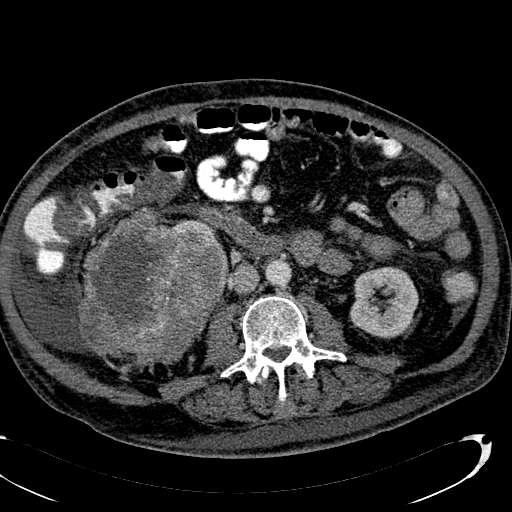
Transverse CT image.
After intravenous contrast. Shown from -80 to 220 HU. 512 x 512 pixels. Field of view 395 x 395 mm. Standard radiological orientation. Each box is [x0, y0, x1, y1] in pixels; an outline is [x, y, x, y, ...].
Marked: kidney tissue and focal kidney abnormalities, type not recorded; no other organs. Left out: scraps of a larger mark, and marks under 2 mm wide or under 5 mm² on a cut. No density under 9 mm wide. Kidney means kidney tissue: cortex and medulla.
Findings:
Right kidney tissue: in two parts, outline [101, 356, 109, 358, 125, 359, 139, 367, 134, 369, 134, 373, 118, 373, 112, 370, 103, 361] and outline [218, 297, 220, 297, 220, 300, 218, 303, 216, 312, 205, 333, 202, 338, 195, 345, 190, 346, 192, 340, 206, 321, 206, 319, 214, 307]. Left kidney tissue: outline [385, 267, 398, 268, 399, 270, 406, 272, 410, 276, 413, 284, 415, 285, 417, 293, 419, 294, 419, 303, 417, 304, 416, 310, 413, 313, 410, 325, 399, 336, 390, 338, 373, 336, 372, 334, 363, 331, 362, 329, 356, 327, 354, 322, 351, 320, 350, 316, 351, 306, 353, 305, 355, 300, 354, 288, 356, 279, 363, 273, 379, 270, 380, 268], at the level of its lower pole.
| Finding | Site and notes | Size | Density | Location |
|---|---|---|---|---|
| focal abnormality, right kidney | - | 129 x 105 mm | mean about 45 HU | outline [148, 208, 153, 208, 160, 213, 161, 216, 157, 221, 157, 224, 160, 227, 168, 225, 181, 225, 188, 221, 197, 221, 204, 225, 211, 234, 218, 240, 225, 251, 228, 258, 228, 264, 225, 273, 224, 285, 220, 296, 217, 299, 214, 308, 206, 322, 192, 341, 188, 350, 181, 356, 178, 361, 174, 363, 158, 362, 150, 366, 138, 366, 124, 359, 99, 356, 85, 342, 83, 337, 82, 326, 78, 317, 78, 308, 84, 294, 84, 266, 91, 252, 110, 233, 114, 231, 115, 226, 119, 221, 125, 219, 135, 212] |
The left kidney shows no marked focal abnormality here.